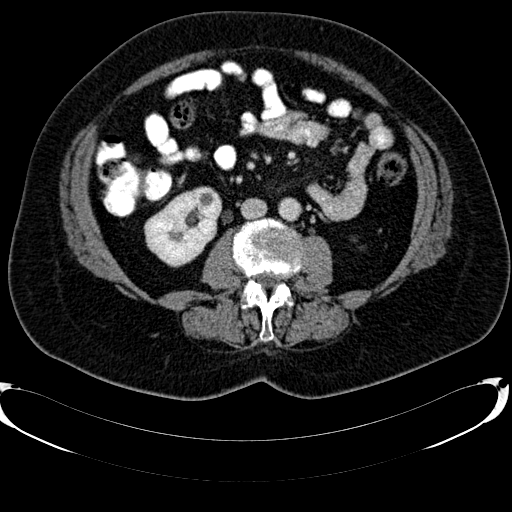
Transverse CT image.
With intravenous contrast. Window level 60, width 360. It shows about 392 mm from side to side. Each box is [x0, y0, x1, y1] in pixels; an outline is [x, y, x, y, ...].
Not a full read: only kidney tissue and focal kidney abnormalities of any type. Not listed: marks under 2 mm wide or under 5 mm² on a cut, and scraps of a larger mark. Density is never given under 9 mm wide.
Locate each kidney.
Right kidney tissue: outline [203, 187, 213, 189, 221, 200, 221, 213, 216, 220, 215, 233, 212, 238, 205, 244, 200, 253, 191, 261, 180, 266, 169, 264, 162, 260, 156, 253, 148, 248, 146, 241, 146, 221, 149, 221, 160, 213, 176, 197, 185, 192, 190, 192, 195, 189], at the level of its lower pole. This cut lies at the very end of the left kidney.
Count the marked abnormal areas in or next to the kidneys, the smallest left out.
One.
- The right kidney has a focal lesion of 11 mm, anteromedial part, at [199, 192, 214, 206]; attenuation near 25 HU, lower than the kidney tissue beside it (about 150 HU).